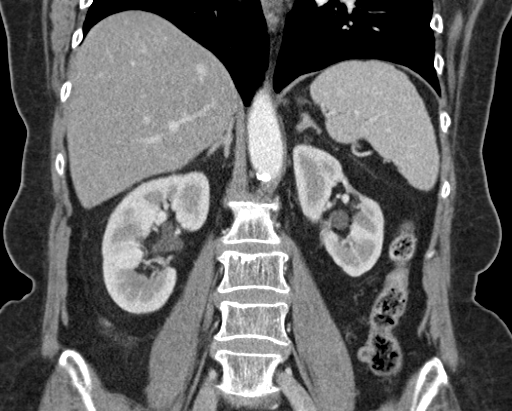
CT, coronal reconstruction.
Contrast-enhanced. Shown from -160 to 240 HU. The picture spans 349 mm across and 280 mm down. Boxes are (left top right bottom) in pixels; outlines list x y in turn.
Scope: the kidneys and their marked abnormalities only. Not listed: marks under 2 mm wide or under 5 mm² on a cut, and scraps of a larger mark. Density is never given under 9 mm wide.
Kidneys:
Right kidney (99 170 212 317). Left kidney tissue: (291 144 386 280).